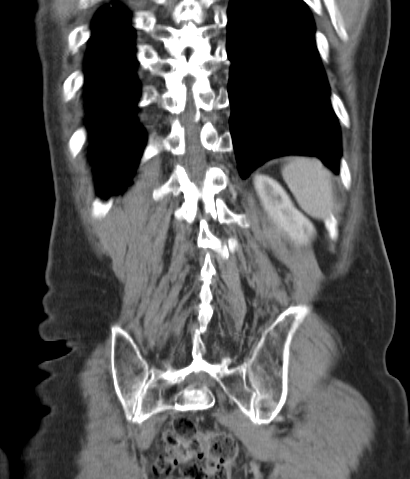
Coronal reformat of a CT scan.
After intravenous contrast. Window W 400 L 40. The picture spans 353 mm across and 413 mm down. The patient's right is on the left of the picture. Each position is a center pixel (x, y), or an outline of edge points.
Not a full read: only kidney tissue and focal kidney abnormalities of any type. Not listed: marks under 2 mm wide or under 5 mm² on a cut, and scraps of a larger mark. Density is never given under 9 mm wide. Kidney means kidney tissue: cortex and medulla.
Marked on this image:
No right kidney on this image. Left kidney tissue: outline (258, 174) (267, 175) (276, 180) (283, 187) (294, 205) (312, 222) (315, 229) (315, 235) (312, 242) (308, 245) (302, 246) (290, 242) (272, 224) (262, 207) (255, 189) (254, 180).